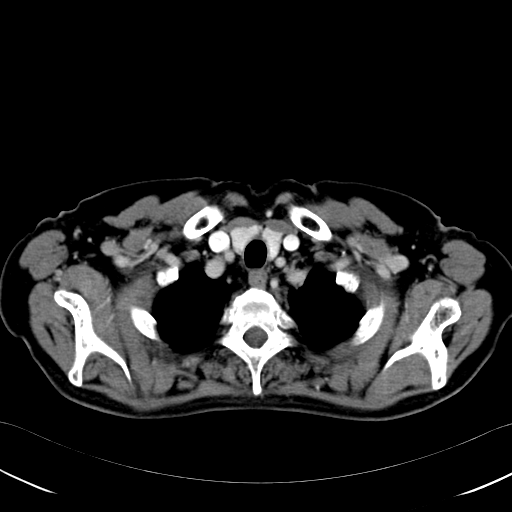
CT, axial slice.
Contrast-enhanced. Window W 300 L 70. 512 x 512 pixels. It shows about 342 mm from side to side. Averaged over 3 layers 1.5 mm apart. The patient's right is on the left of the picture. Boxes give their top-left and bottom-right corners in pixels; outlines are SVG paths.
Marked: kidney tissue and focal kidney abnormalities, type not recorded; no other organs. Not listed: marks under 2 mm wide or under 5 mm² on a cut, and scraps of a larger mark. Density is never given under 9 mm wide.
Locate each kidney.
This slice is about 25 cm above the level of the kidneys and shows no kidney.
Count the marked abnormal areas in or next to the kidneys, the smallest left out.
None.